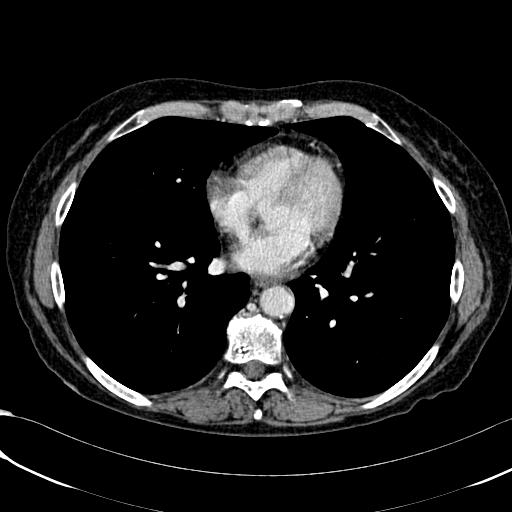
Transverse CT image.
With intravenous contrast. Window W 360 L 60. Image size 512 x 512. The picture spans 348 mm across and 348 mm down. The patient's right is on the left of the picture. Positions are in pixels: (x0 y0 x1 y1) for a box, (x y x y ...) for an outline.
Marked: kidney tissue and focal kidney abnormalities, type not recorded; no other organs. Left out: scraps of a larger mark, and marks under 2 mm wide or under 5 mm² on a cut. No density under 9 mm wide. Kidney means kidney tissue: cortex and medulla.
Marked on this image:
No kidney is on this slice, which lies about 10 cm above the level of the kidneys.